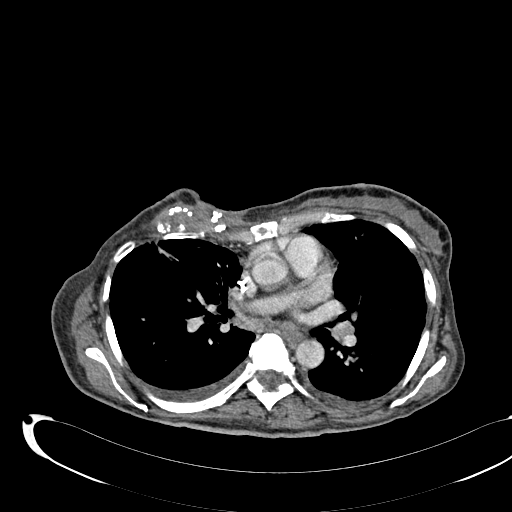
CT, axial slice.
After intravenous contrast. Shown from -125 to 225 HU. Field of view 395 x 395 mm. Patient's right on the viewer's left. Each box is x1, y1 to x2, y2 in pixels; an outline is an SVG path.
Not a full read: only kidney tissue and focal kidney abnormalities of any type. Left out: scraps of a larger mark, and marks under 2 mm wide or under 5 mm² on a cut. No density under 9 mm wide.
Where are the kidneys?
No kidney is on this slice, which lies roughly 11 cm above the level of the kidneys.
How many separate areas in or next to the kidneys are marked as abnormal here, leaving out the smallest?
None.